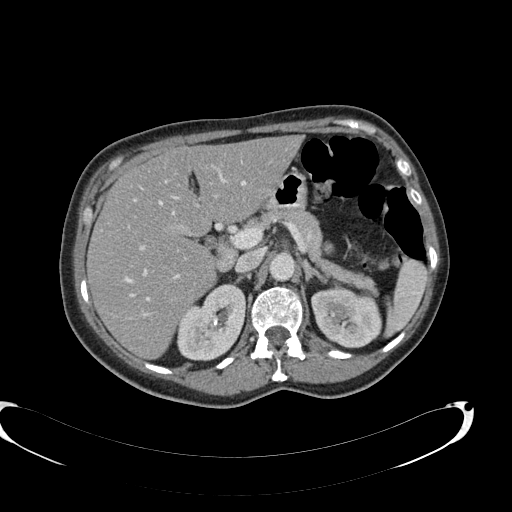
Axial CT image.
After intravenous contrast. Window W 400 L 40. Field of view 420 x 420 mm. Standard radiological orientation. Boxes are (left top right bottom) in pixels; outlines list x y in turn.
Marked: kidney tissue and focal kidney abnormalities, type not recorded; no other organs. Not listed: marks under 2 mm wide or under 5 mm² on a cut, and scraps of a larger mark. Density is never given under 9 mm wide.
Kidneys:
Right kidney tissue: outline (220 286 233 286 235 288 238 288 244 295 245 319 242 329 240 330 238 336 230 348 222 355 210 360 189 359 182 354 178 344 178 333 181 321 189 310 196 306 204 305 208 296). Left kidney tissue: outline (332 289 346 290 353 295 359 295 361 297 370 298 374 301 375 305 377 306 380 321 382 322 382 328 380 329 379 334 371 343 357 348 346 347 328 339 319 329 316 322 315 314 313 313 312 296 318 293 319 291), cut through its upper pole.
No focal abnormality is marked in either kidney on this image.